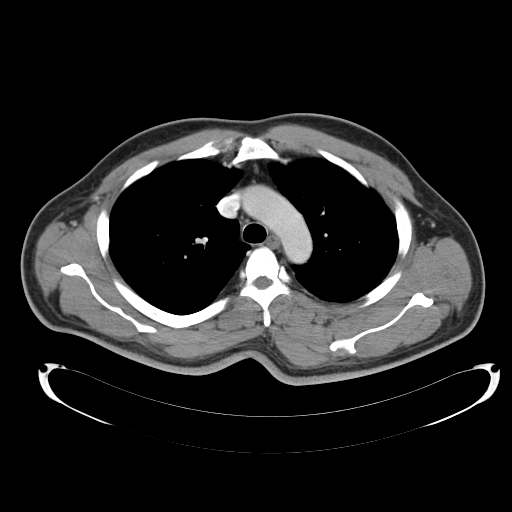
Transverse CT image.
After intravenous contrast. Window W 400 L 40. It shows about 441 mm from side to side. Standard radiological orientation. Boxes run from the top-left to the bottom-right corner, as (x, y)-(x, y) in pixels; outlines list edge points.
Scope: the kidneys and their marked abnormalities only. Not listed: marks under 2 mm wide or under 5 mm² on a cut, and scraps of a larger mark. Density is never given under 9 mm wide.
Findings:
No kidney is on this slice, which lies about 18 cm above the level of the kidneys.